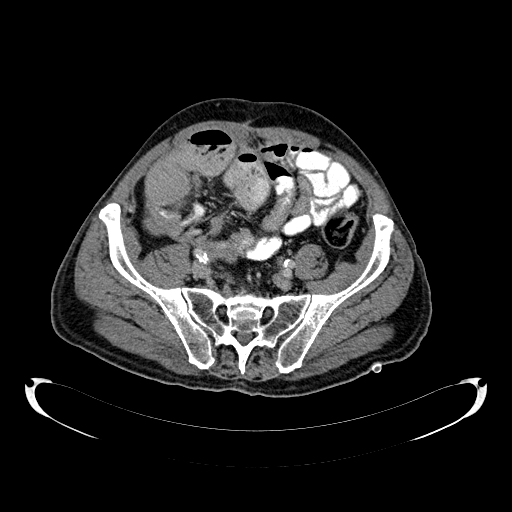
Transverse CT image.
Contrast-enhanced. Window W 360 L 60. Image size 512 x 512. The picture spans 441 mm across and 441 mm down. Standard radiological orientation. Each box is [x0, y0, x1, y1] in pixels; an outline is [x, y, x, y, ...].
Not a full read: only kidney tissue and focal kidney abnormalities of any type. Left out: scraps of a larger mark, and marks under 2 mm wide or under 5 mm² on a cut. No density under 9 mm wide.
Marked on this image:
This slice is about 4 cm below the level of the kidneys and shows no kidney.